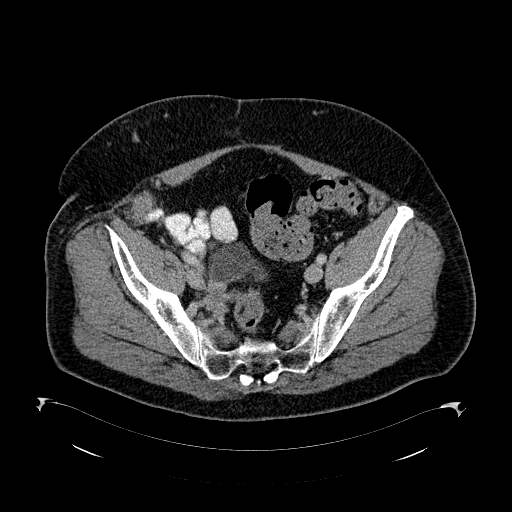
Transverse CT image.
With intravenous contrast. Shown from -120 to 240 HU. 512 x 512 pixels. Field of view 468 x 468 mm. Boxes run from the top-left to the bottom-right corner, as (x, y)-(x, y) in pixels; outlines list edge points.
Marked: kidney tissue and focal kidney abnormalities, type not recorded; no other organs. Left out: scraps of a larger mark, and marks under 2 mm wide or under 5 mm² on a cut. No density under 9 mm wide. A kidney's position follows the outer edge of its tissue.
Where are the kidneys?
This slice is roughly 15 cm below the level of the kidneys and shows no kidney.
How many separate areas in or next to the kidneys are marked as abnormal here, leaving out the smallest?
None.